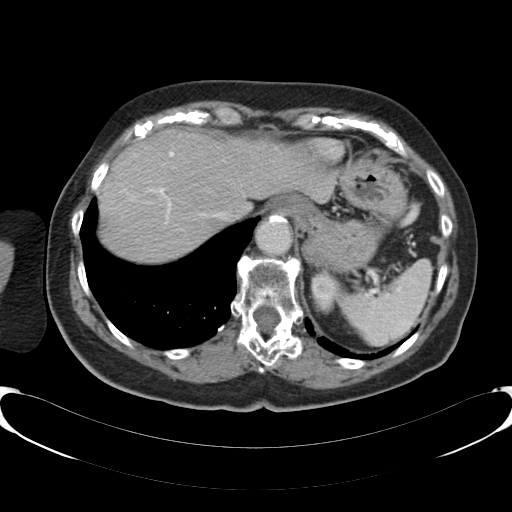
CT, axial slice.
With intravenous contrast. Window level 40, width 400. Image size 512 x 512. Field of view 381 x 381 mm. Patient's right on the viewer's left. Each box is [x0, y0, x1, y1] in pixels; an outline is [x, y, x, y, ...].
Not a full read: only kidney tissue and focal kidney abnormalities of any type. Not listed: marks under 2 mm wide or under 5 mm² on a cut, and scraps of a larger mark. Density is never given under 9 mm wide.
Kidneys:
No right kidney on this image. Left kidney tissue: [310, 274, 342, 313], cut through its upper pole.
No focal abnormality is marked in the left kidney on this image.